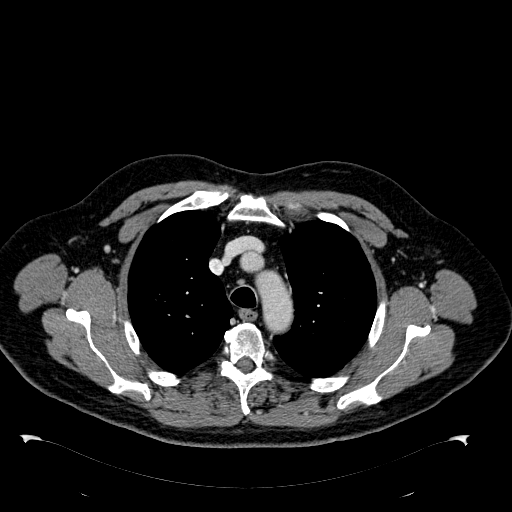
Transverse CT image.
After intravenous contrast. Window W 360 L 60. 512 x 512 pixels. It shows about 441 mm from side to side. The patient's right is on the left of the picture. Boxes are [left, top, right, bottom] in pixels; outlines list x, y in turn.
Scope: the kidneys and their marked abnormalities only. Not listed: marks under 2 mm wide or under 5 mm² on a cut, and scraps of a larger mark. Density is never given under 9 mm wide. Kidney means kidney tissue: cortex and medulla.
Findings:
No kidney is on this slice, which lies about 19 cm above the level of the kidneys.